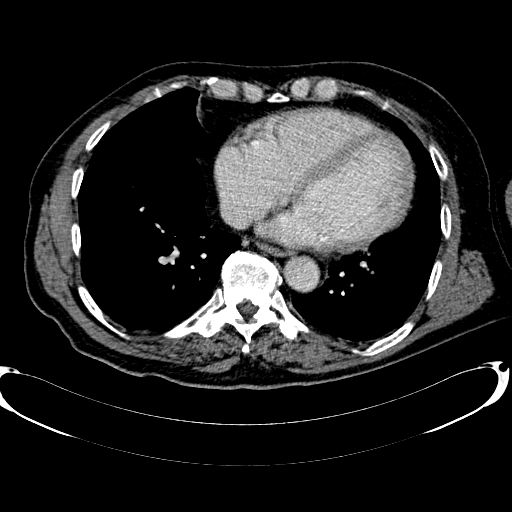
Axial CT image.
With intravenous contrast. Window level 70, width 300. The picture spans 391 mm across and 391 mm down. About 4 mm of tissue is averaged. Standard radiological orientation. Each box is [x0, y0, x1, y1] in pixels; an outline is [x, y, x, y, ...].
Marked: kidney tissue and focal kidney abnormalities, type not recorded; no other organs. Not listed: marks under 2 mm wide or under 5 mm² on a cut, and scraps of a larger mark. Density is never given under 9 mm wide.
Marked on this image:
No kidney is on this slice, which lies roughly 9 cm above the level of the kidneys.